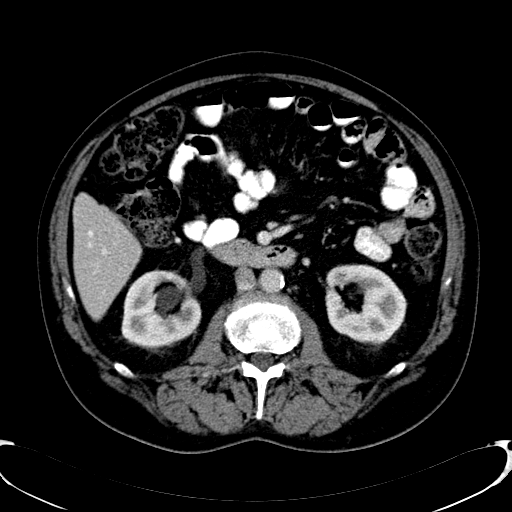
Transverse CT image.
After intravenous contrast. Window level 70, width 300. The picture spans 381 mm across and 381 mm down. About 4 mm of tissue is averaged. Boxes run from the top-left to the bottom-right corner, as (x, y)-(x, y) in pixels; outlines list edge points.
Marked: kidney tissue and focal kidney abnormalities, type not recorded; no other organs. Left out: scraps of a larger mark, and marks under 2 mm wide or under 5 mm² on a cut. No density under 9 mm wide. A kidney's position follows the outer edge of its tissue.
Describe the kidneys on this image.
The right renal parenchyma is at (119, 268)-(202, 351), at the level of its mid portion. Left kidney tissue: (323, 263)-(408, 346), at the level of its mid portion.
No lesion is recorded in either kidney on this cut.